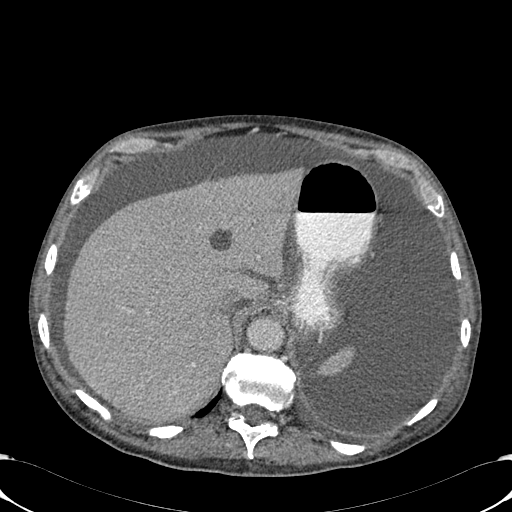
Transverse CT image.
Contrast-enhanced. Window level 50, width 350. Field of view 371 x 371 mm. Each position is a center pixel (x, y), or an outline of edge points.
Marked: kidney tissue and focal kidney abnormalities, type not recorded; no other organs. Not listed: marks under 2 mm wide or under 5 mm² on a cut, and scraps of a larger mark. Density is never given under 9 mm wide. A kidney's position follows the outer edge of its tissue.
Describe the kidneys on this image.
The slice lies above the level of the kidneys, by about 5 cm; no kidney tissue is cut.